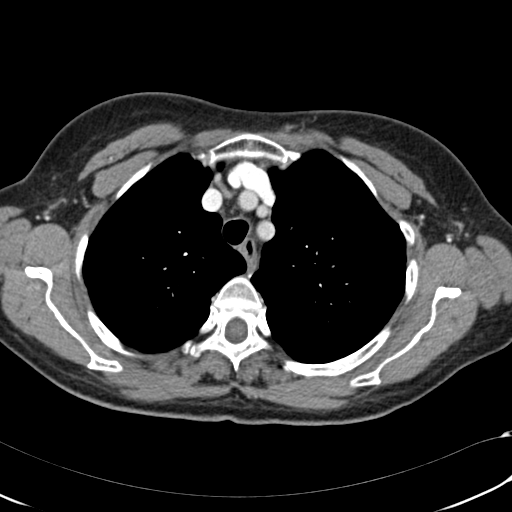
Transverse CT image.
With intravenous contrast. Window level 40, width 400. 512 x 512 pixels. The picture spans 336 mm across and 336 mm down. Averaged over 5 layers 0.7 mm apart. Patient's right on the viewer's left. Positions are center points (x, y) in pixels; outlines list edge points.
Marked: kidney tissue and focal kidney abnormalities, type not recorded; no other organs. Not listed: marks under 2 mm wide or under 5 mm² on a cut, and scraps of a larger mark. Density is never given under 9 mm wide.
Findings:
This slice is roughly 21 cm above the level of the kidneys and shows no kidney.